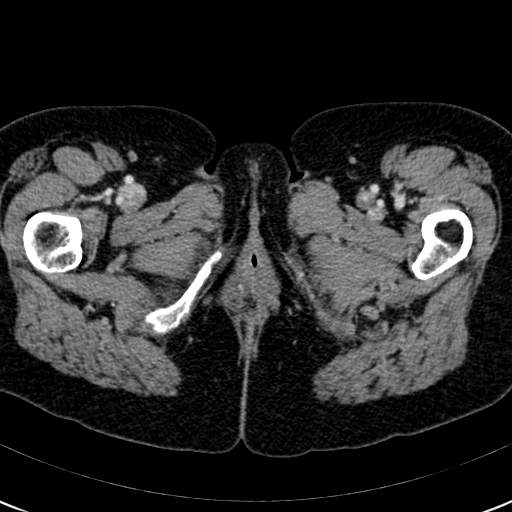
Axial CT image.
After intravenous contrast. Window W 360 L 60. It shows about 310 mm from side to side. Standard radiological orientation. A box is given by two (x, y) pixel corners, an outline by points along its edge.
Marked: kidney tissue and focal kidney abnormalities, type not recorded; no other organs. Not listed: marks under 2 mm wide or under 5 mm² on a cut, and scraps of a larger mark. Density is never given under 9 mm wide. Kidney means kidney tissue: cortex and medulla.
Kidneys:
This slice is about 26 cm below the level of the kidneys and shows no kidney.